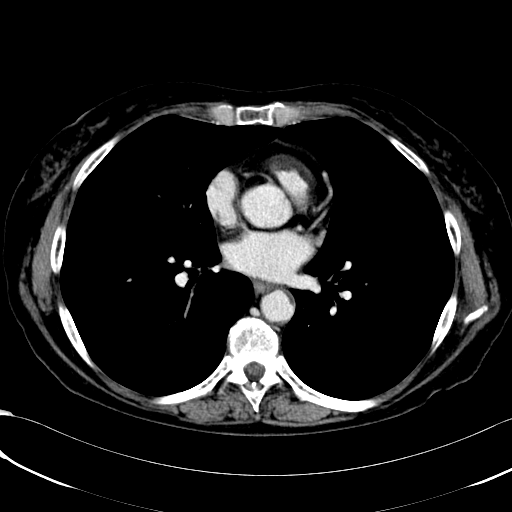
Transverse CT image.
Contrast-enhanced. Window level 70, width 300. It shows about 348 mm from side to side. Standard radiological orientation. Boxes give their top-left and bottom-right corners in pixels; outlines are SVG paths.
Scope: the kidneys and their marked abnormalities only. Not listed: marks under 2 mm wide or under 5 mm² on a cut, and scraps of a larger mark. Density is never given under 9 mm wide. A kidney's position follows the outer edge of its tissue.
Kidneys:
This slice is roughly 12 cm above the level of the kidneys and shows no kidney.